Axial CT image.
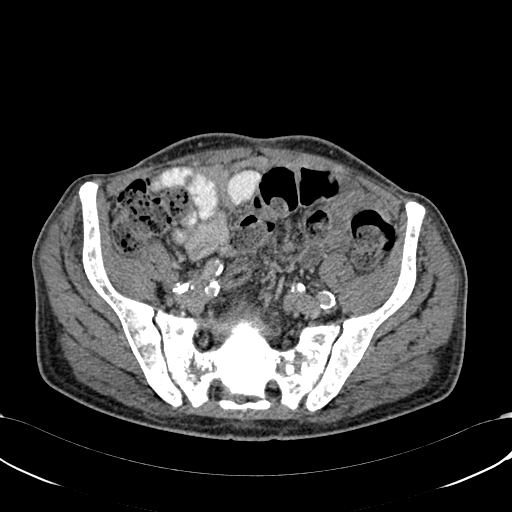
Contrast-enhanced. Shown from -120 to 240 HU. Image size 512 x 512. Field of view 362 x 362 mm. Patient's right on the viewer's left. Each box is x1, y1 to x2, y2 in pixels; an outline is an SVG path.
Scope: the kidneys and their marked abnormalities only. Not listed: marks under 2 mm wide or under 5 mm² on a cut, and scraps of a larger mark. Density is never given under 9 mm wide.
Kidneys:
The slice lies below the level of the kidneys, by roughly 8 cm; no kidney tissue is cut.